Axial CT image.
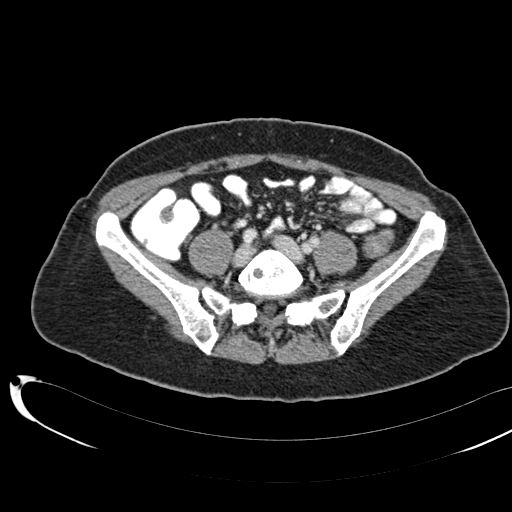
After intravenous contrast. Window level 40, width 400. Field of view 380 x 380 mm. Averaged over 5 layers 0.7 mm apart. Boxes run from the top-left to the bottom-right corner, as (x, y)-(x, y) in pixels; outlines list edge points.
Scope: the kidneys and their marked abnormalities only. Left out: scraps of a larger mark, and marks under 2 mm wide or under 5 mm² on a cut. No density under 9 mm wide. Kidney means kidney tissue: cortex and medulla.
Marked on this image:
The slice lies below the level of the kidneys, by roughly 5 cm; no kidney tissue is cut.